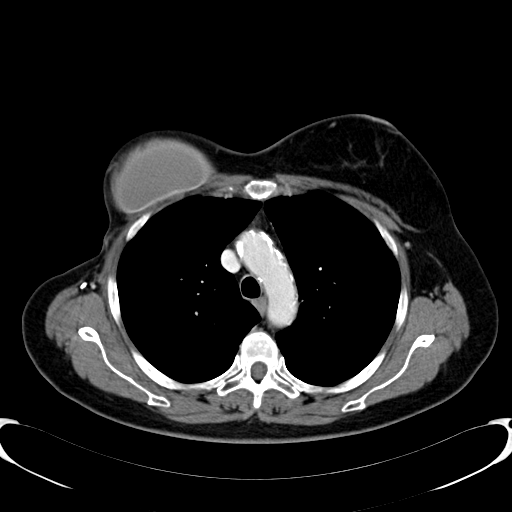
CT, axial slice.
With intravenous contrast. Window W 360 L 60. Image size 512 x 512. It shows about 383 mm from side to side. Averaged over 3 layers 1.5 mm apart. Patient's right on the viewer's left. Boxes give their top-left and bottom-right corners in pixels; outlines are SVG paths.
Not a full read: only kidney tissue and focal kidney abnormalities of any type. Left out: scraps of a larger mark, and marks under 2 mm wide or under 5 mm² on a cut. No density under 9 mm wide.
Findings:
No kidney is on this slice, which lies roughly 19 cm above the level of the kidneys.